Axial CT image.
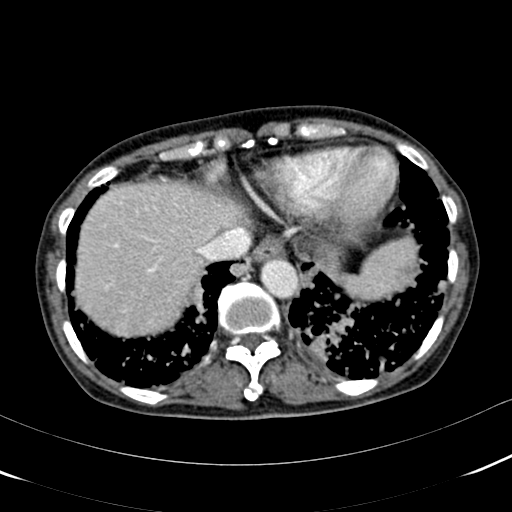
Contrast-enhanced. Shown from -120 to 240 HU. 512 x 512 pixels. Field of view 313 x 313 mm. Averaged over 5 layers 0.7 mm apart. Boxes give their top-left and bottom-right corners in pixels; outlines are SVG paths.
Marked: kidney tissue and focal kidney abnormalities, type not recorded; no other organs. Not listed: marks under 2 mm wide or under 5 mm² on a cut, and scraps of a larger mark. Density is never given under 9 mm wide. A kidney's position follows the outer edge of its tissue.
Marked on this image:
The slice lies above the level of the kidneys, by about 3 cm; no kidney tissue is cut.